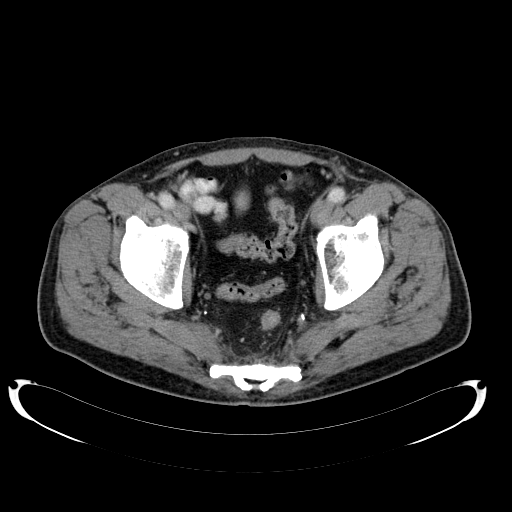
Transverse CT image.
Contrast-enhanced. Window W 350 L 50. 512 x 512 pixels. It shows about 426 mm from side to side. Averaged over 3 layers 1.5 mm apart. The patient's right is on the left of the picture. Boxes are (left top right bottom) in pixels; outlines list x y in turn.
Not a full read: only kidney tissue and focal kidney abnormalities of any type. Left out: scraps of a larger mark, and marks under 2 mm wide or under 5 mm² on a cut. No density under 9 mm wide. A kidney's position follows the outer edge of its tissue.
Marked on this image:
No kidney is on this slice, which lies about 13 cm below the level of the kidneys.